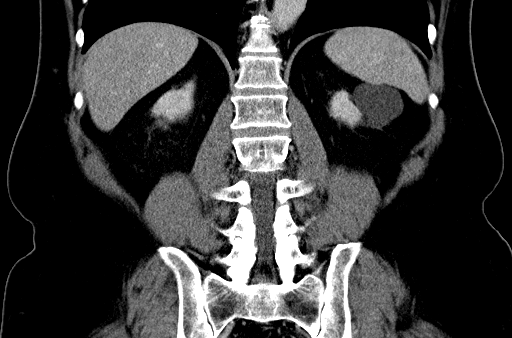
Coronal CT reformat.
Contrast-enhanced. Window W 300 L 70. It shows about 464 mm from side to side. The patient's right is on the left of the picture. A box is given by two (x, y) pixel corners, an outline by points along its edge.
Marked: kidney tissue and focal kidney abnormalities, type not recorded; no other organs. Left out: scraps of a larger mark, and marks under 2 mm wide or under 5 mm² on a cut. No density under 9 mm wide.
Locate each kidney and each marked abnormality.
Right kidney tissue: (149, 82)-(196, 125). Left kidney tissue: outline (338, 91) (345, 91) (349, 93) (350, 99) (359, 109) (362, 115) (362, 120) (353, 127) (342, 120) (335, 118) (329, 110) (330, 102) (334, 95).
The left kidney has a lesion of 46 mm, lateral part, outline (365, 82) (376, 85) (383, 83) (392, 85) (397, 88) (401, 97) (403, 108) (399, 115) (391, 120) (387, 125) (381, 128) (375, 128) (369, 124) (367, 122) (367, 119) (361, 114) (355, 106) (353, 100) (355, 90) (358, 86); mean about 0 HU, close to water in density, darker than the nearby kidney tissue (about 110 HU).
No focal abnormality is marked in the right kidney on this image.